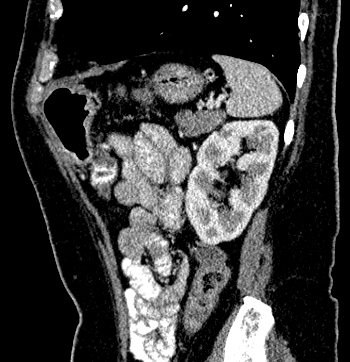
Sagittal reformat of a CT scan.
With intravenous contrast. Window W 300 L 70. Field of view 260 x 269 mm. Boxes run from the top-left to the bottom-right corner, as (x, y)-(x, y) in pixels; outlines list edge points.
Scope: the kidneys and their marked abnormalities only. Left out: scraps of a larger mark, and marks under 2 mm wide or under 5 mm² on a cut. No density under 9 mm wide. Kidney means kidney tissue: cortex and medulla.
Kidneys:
Left kidney (184, 118)-(280, 246).
No focal lesion is recorded in the left kidney on this cut.